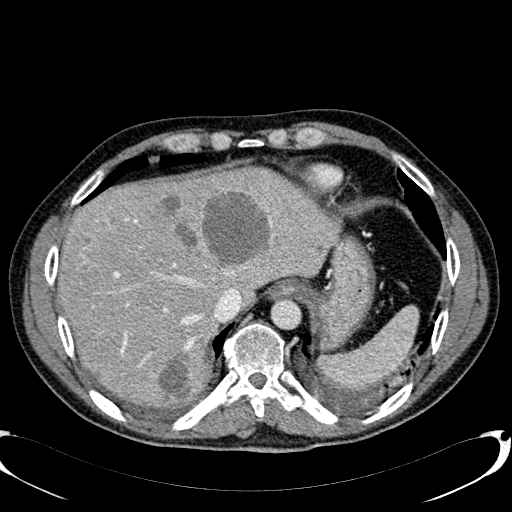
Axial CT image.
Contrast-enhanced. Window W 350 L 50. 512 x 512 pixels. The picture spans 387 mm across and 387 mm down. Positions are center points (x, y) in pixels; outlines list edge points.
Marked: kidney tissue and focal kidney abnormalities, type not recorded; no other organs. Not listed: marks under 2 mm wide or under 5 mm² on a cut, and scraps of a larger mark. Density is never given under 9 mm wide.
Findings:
The slice lies above the level of the kidney, by roughly 4 cm; no kidney tissue is cut.